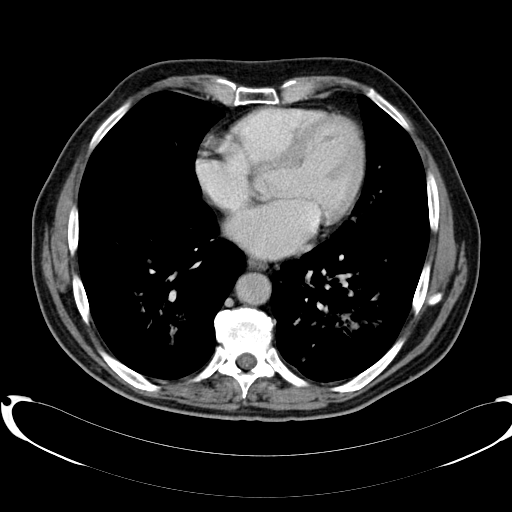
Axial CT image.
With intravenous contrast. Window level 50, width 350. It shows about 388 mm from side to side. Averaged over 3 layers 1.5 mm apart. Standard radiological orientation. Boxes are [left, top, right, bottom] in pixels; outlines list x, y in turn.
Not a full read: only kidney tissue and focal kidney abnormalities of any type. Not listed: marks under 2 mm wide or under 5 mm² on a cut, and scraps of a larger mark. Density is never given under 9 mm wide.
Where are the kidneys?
This slice is roughly 12 cm above the level of the kidneys and shows no kidney.
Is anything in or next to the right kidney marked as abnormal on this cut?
No.
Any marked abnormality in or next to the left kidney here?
No.